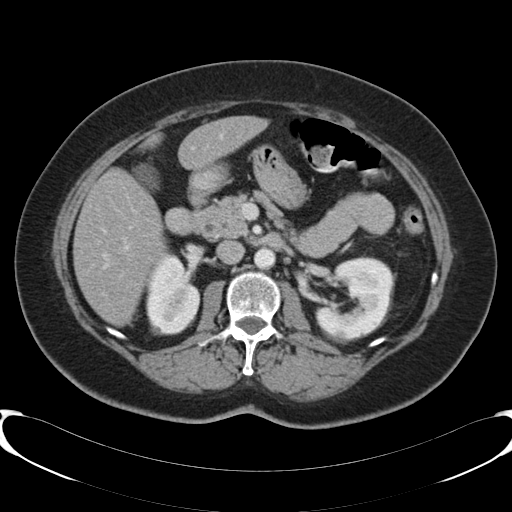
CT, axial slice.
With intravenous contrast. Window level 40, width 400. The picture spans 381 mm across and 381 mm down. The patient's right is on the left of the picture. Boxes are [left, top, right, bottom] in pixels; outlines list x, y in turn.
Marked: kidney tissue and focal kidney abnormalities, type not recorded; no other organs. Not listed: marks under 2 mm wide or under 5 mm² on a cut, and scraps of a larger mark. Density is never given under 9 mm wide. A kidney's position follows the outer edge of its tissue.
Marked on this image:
Right kidney tissue: [146, 253, 202, 336]. The left renal parenchyma is at [315, 257, 394, 346], cut through its middle third.
Focal abnormality of the right kidney, posterior part, 1.1 x 0.7 cm, at [149, 324, 162, 338]. Left renal focal abnormality, at [334, 332, 345, 341]; only its edge is cut here. Focal abnormality of the left kidney, at [360, 332, 365, 337]; smaller than 5 mm in this plane.